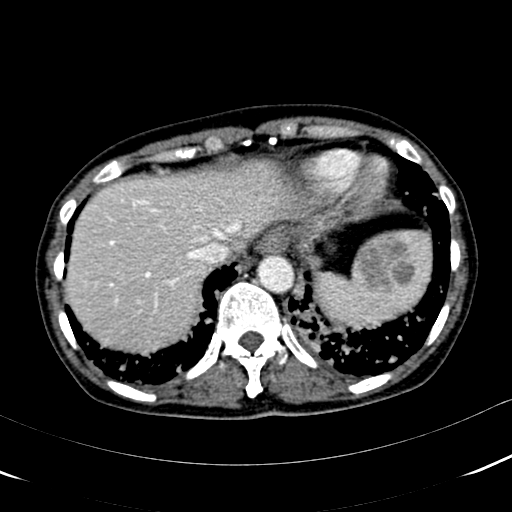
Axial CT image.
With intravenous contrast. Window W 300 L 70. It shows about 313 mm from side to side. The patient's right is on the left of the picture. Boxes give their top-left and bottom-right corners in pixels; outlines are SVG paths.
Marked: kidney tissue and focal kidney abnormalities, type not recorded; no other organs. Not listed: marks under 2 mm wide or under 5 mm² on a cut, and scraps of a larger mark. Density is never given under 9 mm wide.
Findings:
The slice lies above the level of the kidneys, by less than 3 cm; no kidney tissue is cut.